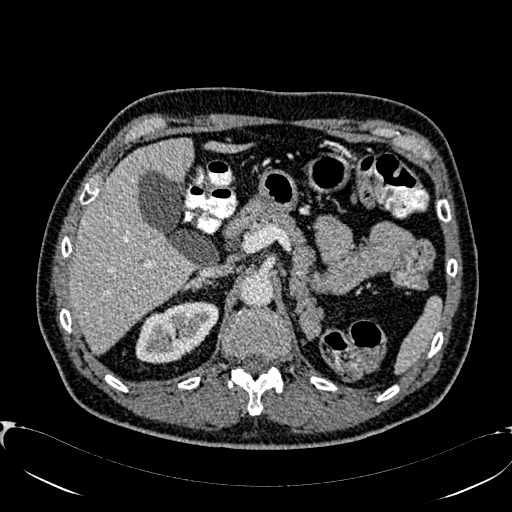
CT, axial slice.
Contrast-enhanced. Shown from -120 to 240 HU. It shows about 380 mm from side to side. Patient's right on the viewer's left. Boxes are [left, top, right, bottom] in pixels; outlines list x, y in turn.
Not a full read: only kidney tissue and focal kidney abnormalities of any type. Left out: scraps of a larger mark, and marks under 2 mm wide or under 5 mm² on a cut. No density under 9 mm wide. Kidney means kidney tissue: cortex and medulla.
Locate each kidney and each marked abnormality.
Right kidney [134, 301, 221, 364], at the level of its upper pole. No left kidney on this image.
The right kidney shows no marked focal lesion here.